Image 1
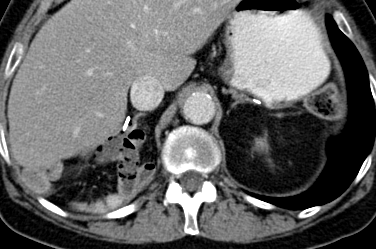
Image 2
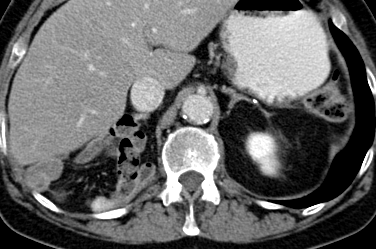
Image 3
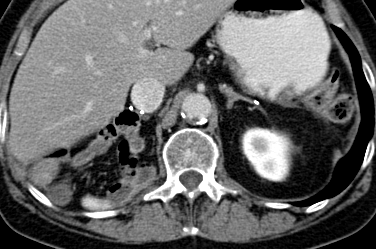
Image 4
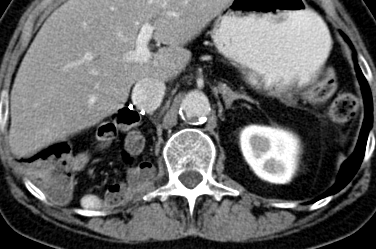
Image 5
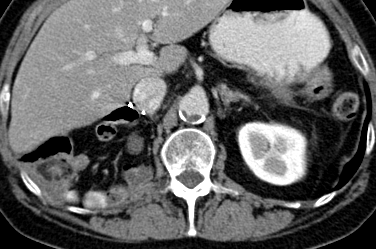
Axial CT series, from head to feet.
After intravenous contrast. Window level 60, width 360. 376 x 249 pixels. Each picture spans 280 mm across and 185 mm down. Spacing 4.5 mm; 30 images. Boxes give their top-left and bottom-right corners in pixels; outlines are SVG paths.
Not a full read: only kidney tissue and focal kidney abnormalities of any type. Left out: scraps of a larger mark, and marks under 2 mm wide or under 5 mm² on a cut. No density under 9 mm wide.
Left kidney: first seen on image 2. On image 2, left kidney x1=244 y1=130 x2=282 y2=179. No lesion is marked on images 1 to 5.
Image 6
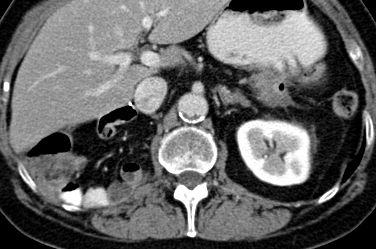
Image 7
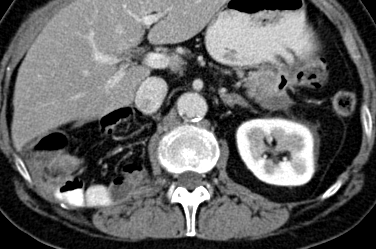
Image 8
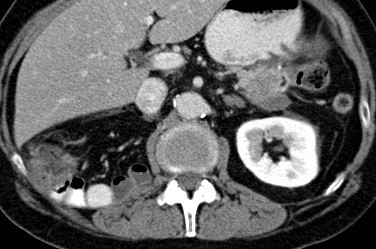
Image 8: left kidney x1=235 y1=114 x2=321 y2=189. No lesion is marked on images 6 to 8.
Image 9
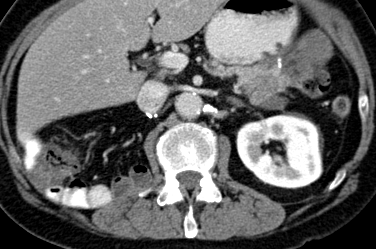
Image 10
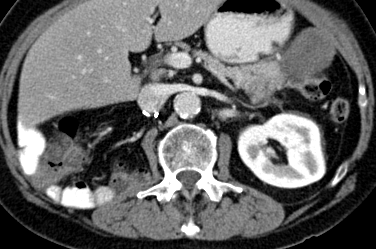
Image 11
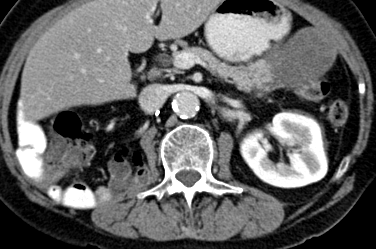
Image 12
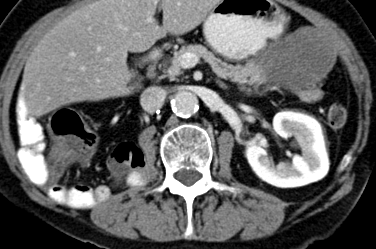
Image 12: left kidney x1=244 y1=109 x2=332 y2=189. Images 9 to 12: no lesion recorded.
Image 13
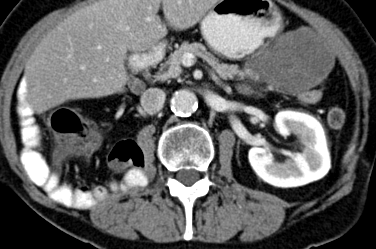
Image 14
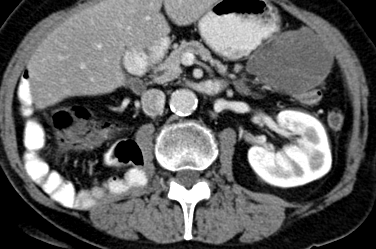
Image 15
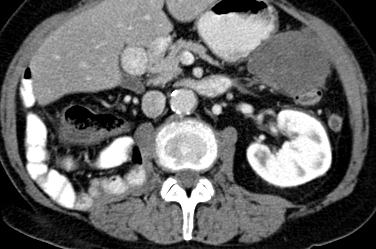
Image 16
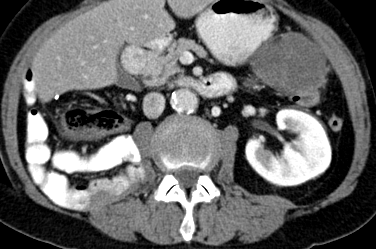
Image 16: left kidney x1=244 y1=108 x2=334 y2=188. Images 13 to 16: no lesion recorded.
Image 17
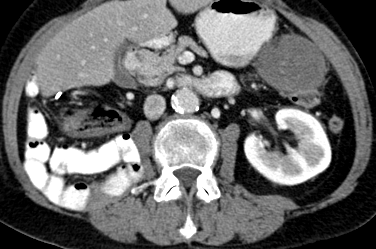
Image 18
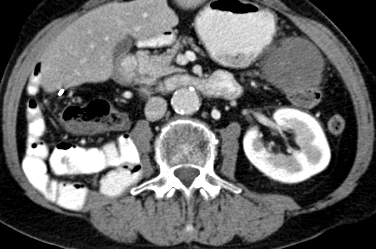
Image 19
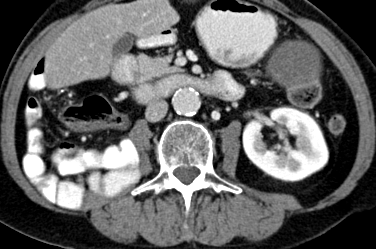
Image 17: left kidney x1=243 y1=106 x2=334 y2=187. Images 17 to 19: no lesion recorded.
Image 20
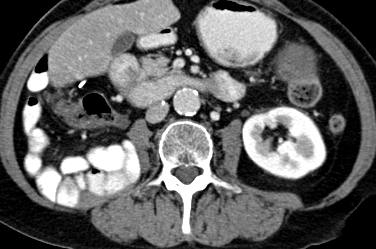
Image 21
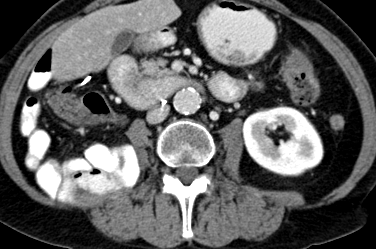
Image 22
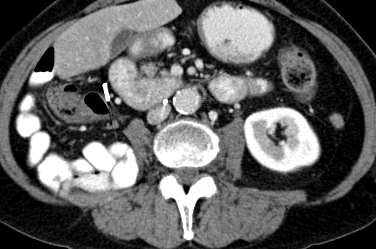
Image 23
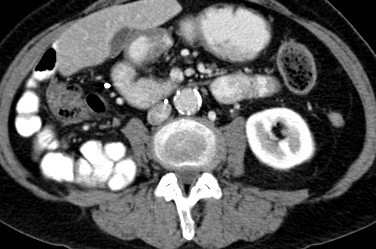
Image 22: left kidney x1=243 y1=105 x2=321 y2=175. No lesion is marked on images 20 to 23.
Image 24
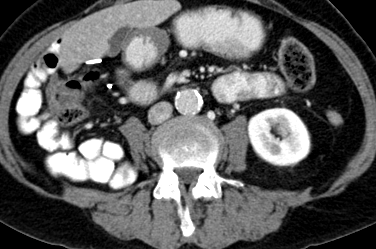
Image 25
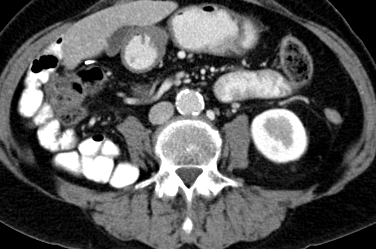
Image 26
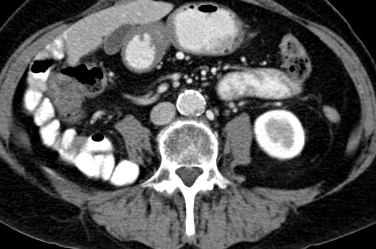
On image 24, left kidney x1=247 y1=106 x2=312 y2=168. No lesion is marked on images 24 to 26.
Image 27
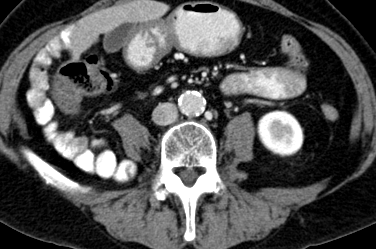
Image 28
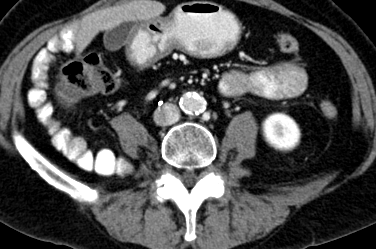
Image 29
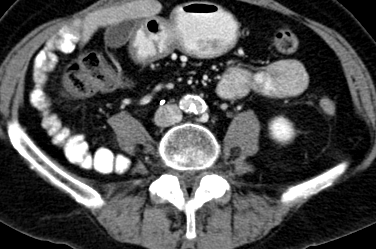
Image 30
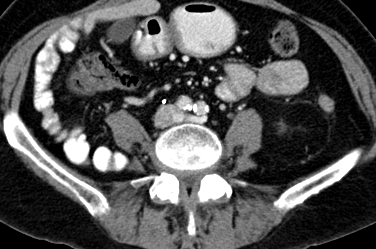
Image 29: left kidney x1=267 y1=114 x2=297 y2=145. No lesion is marked on images 27 to 30. The left kidney ends on image 29.
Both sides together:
There is no right kidney.
The left kidney measures about 13 cm from pole to pole (tissue volume about 220 mL), with no marked lesions.